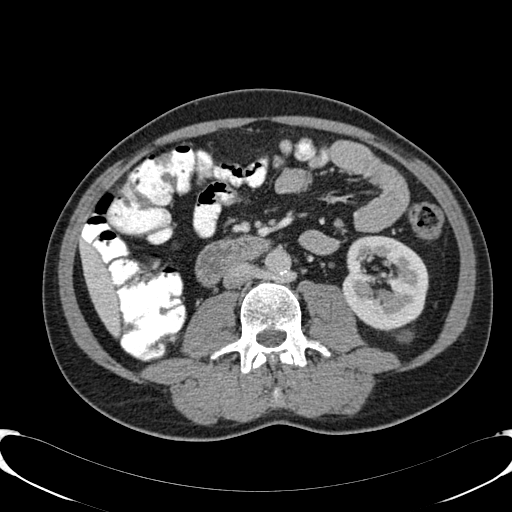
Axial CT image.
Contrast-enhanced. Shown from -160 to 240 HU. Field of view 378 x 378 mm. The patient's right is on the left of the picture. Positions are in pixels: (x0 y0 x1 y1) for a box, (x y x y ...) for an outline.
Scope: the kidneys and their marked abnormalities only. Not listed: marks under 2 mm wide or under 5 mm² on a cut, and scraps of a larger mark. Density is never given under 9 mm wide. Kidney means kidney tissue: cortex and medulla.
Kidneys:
There is no right kidney. Left kidney (342 234 430 331).
Abnormality of the left kidney, posterior part, 14 mm, at (396 330 416 344).